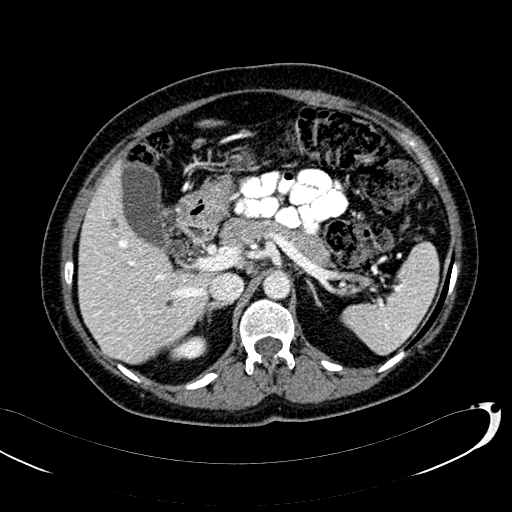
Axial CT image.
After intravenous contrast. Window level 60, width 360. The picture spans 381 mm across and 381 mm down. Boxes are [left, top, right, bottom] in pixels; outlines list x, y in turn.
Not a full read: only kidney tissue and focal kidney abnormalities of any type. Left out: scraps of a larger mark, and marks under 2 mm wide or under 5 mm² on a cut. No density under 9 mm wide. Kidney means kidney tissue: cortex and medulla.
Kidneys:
Right kidney tissue: [166, 335, 209, 361], cut through its upper pole. The left kidney ends at about this level.
No focal abnormality is recorded in the right kidney on this cut.